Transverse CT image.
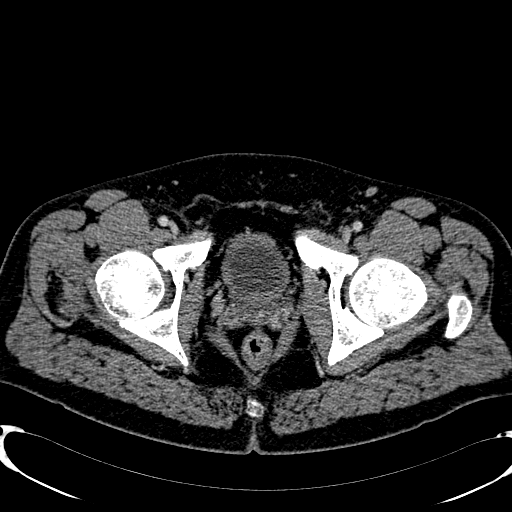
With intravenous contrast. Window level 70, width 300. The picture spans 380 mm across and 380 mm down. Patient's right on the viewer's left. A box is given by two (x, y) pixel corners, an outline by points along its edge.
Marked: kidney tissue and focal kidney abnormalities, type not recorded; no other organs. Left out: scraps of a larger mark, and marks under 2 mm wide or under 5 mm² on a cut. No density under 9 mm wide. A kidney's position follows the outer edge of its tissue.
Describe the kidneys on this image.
No kidney is on this slice, which lies about 22 cm below the level of the kidneys.